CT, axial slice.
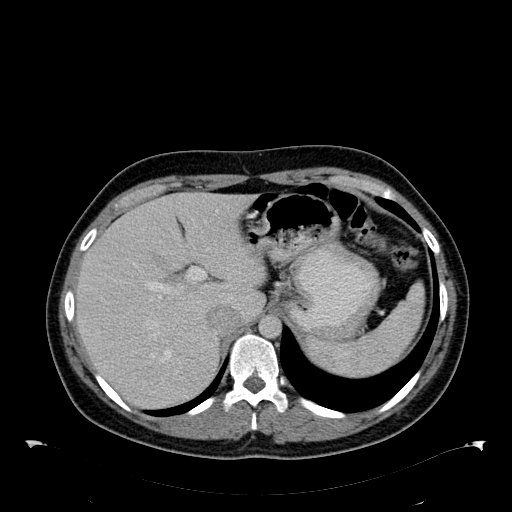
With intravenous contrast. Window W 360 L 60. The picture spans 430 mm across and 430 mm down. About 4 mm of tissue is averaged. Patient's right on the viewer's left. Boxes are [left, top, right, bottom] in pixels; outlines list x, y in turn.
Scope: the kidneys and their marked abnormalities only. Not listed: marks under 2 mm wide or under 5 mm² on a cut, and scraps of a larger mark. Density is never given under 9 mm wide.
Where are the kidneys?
This slice is less than 3 cm above the level of the kidneys and shows no kidney.
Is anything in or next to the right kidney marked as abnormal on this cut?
No.
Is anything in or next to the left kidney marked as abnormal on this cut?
No.